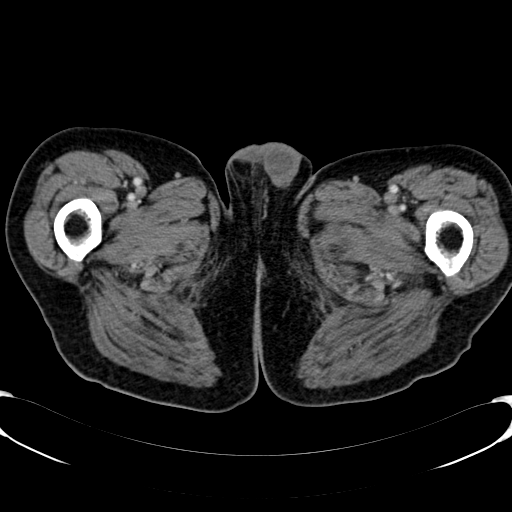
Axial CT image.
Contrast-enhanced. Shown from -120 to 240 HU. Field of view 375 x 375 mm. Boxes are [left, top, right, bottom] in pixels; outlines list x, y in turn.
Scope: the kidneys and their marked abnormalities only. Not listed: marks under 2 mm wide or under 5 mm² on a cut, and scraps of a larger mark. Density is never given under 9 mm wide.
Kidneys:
This slice is roughly 25 cm below the level of the kidneys and shows no kidney.